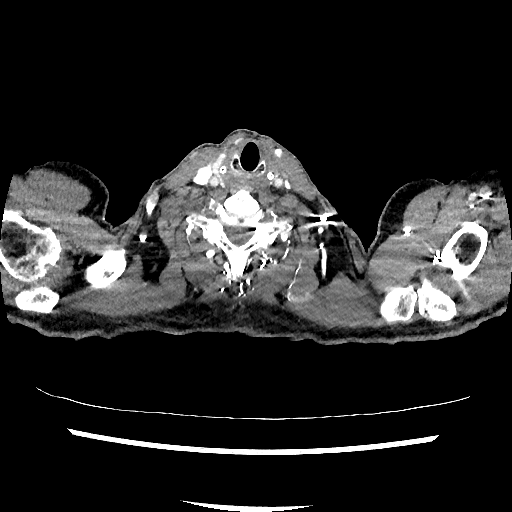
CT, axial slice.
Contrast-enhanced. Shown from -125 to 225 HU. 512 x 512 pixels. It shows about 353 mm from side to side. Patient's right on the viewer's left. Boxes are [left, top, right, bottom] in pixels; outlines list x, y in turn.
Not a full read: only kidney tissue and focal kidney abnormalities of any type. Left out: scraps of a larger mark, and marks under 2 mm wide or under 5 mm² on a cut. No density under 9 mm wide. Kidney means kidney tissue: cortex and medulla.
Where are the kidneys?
This slice is about 26 cm above the level of the kidneys and shows no kidney.
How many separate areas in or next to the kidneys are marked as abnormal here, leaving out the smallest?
None.